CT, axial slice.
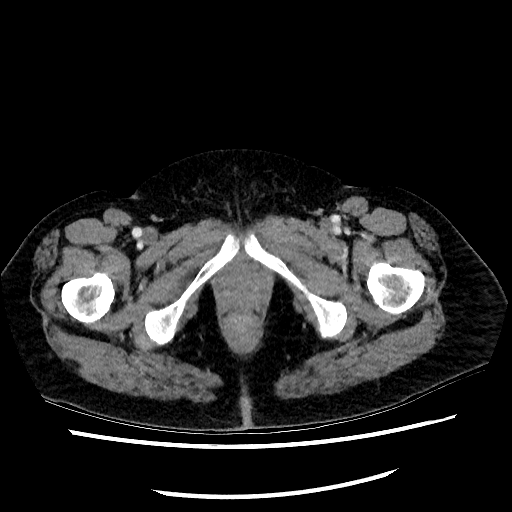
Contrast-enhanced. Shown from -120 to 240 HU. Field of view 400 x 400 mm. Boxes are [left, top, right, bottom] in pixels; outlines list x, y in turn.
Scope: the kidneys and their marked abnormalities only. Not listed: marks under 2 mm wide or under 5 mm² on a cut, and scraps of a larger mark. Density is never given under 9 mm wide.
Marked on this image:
This slice is roughly 18 cm below the level of the kidneys and shows no kidney.